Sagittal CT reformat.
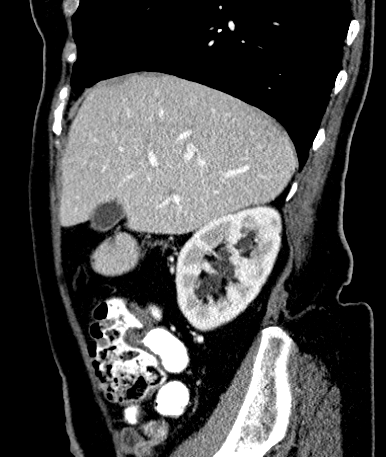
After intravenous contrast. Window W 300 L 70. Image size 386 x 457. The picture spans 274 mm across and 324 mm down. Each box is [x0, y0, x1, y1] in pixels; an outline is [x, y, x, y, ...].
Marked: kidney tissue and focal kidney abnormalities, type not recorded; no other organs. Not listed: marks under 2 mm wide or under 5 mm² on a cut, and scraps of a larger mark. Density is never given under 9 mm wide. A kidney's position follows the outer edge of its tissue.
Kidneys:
Right kidney tissue: [174, 205, 284, 333].
Focal abnormality of the right kidney, 8 x 6 mm, at [239, 225, 252, 236].